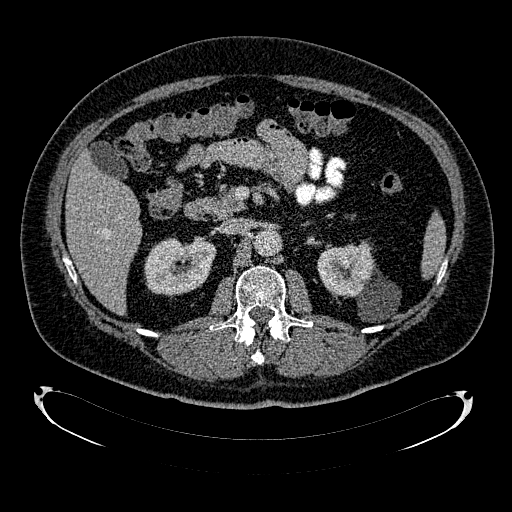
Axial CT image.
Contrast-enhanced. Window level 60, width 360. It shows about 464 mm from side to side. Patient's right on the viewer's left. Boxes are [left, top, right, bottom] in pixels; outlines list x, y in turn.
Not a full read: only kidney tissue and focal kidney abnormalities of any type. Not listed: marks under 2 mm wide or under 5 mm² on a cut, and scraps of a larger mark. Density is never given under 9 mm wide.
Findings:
Right kidney tissue: [143, 236, 218, 298]. Left kidney tissue: outline [368, 242, 371, 245, 371, 255, 374, 261, 375, 269, 370, 279, 364, 283, 364, 286, 360, 294, 357, 296, 341, 296, 329, 291, 326, 286, 322, 283, 317, 270, 317, 262, 320, 255, 324, 251, 335, 247, 354, 244, 357, 248, 360, 244].
The left kidney has a focal lesion of 44 by 43 mm, posterolateral part, outline [370, 276, 374, 279, 378, 279, 382, 277, 385, 280, 394, 283, 401, 291, 399, 305, 393, 318, 388, 318, 380, 322, 369, 322, 363, 321, 358, 315, 360, 309, 357, 304, 357, 296, 363, 289, 364, 282, 366, 282, 370, 278]; mean about 0 HU, lower than the kidney tissue beside it (about 105 HU).
No focal lesion is recorded in the right kidney on this cut.